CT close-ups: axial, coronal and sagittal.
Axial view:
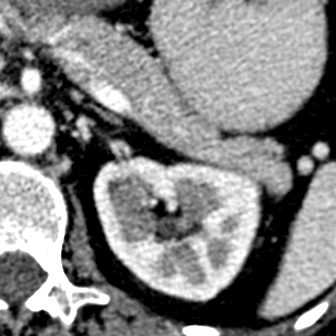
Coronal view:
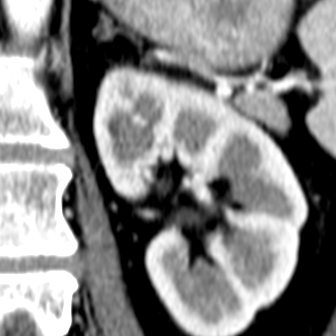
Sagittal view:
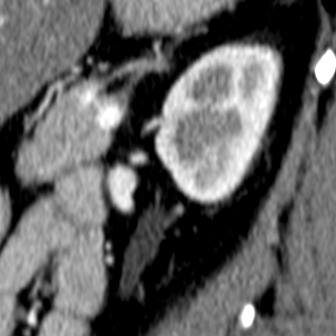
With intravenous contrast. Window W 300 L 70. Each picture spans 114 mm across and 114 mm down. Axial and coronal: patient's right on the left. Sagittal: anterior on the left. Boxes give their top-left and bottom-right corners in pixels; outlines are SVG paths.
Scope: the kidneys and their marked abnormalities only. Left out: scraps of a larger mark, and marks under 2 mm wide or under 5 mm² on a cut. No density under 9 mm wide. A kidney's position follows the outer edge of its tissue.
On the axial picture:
Left kidney tissue: outline M136 158L152 160L164 167L195 163L204 167H213L227 171L231 174L240 175L252 180L256 184L260 192V221L256 233L238 271L210 302L196 303L152 286L123 264L113 250L102 221L99 218V211L95 205V198L93 196V186L97 177L101 174L104 164L109 163L112 160H134Z.
The left kidney shows no marked abnormality here.
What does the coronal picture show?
Left kidney tissue: outline M117 68H133L167 79L187 82L208 91L234 111L257 125L277 147L298 180L307 205V216L299 236L296 269L286 288L278 298L270 305L260 307L251 322L237 335H192L185 331L170 313L155 288L149 273V268L146 264L145 255L159 232L169 228L177 230L186 242L185 251L192 264L205 266L212 265L214 261V251L211 240L223 230H226L228 234V233L229 216L241 207L240 198L232 189L231 181L227 178H221L214 182L191 181V172L182 167L172 146L167 147L160 156L146 168L143 181L149 190L140 192L135 197L130 198L113 187L99 155L93 129V118L100 88L107 74Z.
No abnormality is recorded in the left kidney on this cut.
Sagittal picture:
Left kidney tissue: outline M233 43L261 45L275 52L279 61V74L273 110L268 118L262 145L251 162L247 173L228 195L227 199L216 204H203L197 200L191 199L187 192L176 185L173 175L162 163L158 155L155 144L160 132V112L174 83L198 59L209 54L218 46L230 45Z.
No abnormality is recorded in the left kidney on this cut.